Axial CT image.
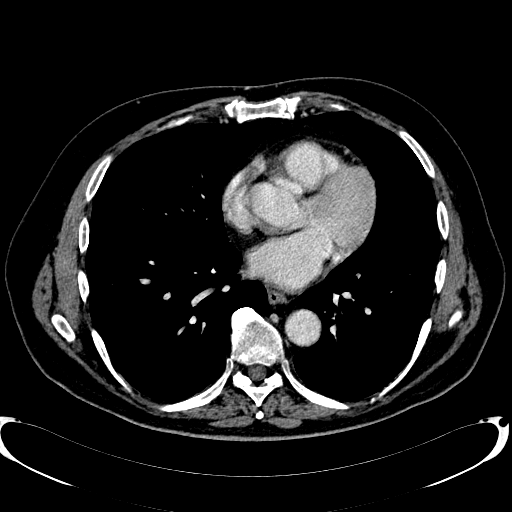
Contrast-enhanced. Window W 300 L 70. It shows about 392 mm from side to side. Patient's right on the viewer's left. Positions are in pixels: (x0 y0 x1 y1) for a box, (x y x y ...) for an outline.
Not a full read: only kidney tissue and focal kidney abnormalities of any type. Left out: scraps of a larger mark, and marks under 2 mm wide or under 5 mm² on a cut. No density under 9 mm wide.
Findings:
No kidney is on this slice, which lies roughly 11 cm above the level of the kidneys.